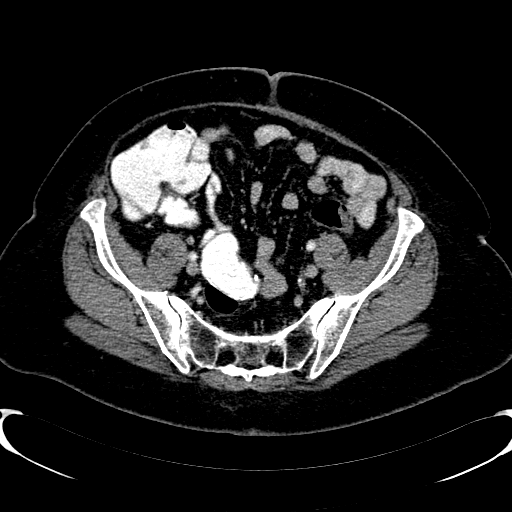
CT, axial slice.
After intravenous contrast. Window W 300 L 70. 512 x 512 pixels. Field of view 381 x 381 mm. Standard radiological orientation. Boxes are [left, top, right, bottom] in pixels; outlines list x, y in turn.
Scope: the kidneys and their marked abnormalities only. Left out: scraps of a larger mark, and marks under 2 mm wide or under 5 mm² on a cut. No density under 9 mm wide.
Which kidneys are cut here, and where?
The slice lies below the level of the kidneys, by roughly 8 cm; no kidney tissue is cut.
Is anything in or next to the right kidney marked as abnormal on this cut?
No.
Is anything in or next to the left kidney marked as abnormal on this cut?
No.